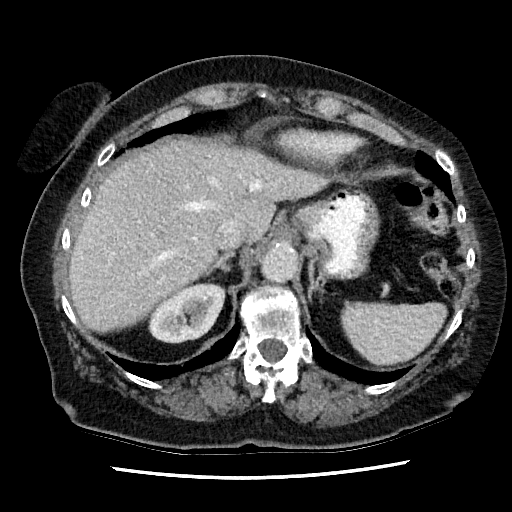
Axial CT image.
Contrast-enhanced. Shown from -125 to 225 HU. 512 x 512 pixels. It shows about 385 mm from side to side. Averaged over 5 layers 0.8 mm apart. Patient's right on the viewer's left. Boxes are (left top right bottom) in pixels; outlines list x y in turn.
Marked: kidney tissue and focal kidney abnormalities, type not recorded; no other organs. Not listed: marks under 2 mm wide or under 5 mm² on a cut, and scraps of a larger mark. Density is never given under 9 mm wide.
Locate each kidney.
Right kidney (148 282 227 345), cut through its upper pole. The left kidney is not seen on this cut.
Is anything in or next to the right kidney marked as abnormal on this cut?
No. No focal lesion is recorded in the right kidney on this cut.
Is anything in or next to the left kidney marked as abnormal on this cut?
No.